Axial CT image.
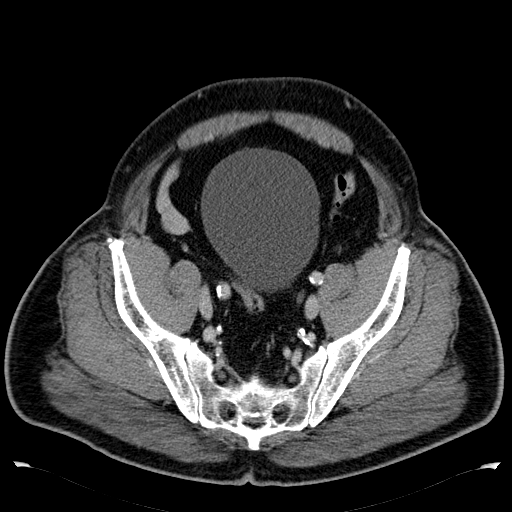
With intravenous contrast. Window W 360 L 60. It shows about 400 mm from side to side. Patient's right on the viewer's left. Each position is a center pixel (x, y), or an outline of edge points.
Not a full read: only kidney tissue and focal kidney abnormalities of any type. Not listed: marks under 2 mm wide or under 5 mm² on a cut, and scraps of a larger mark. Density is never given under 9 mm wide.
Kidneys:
The slice lies below the level of the kidneys, by about 11 cm; no kidney tissue is cut.